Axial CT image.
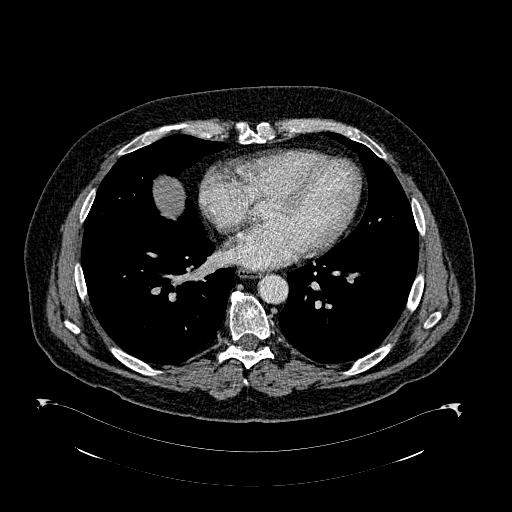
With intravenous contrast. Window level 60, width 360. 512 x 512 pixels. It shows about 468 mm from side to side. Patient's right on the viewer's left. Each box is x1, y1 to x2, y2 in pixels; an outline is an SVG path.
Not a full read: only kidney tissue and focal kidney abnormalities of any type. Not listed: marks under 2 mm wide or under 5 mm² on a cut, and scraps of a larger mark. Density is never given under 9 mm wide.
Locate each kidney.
No kidney is on this slice, which lies roughly 10 cm above the level of the kidneys.
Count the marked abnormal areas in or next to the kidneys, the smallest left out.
None.